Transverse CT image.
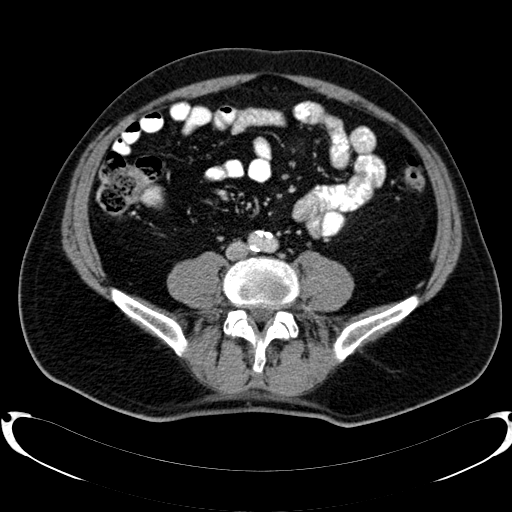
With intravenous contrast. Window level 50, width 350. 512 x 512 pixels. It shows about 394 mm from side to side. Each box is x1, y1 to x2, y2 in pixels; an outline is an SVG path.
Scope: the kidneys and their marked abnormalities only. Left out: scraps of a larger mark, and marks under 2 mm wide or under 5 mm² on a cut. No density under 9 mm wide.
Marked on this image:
No kidney is on this slice, which lies about 3 cm below the level of the kidneys.